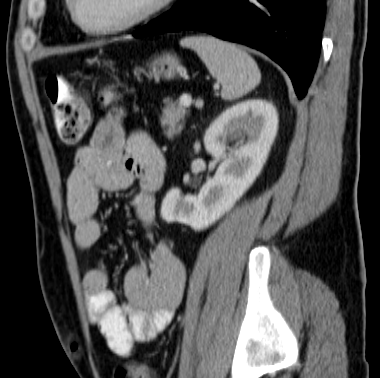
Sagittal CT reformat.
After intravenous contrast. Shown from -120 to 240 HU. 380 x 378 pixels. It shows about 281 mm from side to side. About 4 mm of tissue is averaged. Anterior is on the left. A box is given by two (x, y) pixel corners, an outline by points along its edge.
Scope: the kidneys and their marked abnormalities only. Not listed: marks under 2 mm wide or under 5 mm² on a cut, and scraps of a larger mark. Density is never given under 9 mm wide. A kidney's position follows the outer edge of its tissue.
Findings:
Left kidney tissue: (159, 97)-(280, 232).